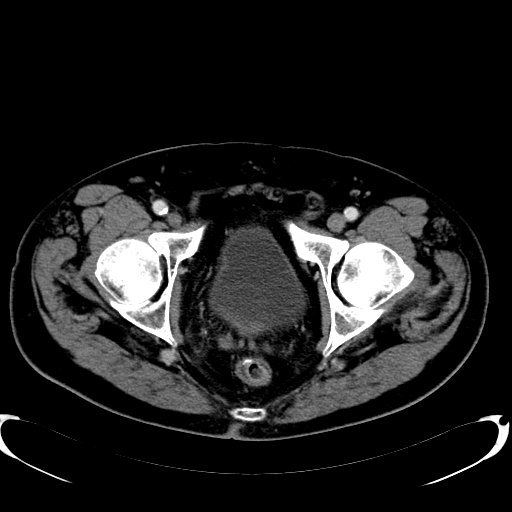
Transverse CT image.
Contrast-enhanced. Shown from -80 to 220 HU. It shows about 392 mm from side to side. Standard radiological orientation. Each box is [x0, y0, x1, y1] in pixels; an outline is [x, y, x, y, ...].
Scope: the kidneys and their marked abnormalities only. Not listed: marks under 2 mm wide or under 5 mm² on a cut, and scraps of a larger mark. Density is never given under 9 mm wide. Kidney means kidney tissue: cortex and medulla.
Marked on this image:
No kidney is on this slice, which lies roughly 14 cm below the level of the kidneys.